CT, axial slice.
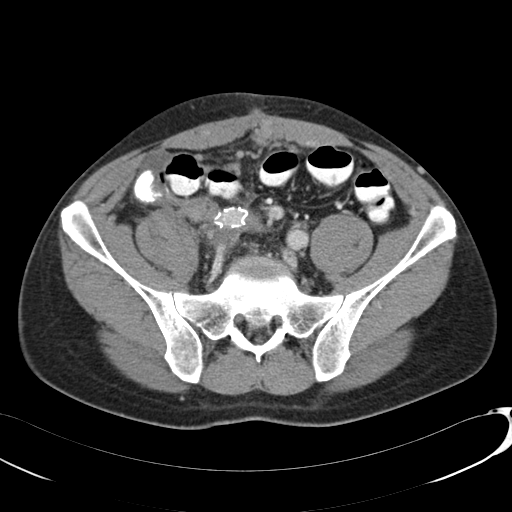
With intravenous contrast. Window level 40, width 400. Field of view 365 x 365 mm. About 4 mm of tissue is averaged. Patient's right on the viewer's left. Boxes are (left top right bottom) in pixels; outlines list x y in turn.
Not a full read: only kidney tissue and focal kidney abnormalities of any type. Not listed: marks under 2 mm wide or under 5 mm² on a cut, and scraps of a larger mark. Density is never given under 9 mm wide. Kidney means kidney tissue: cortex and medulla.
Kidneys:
No kidney is on this slice, which lies roughly 9 cm below the level of the kidneys.